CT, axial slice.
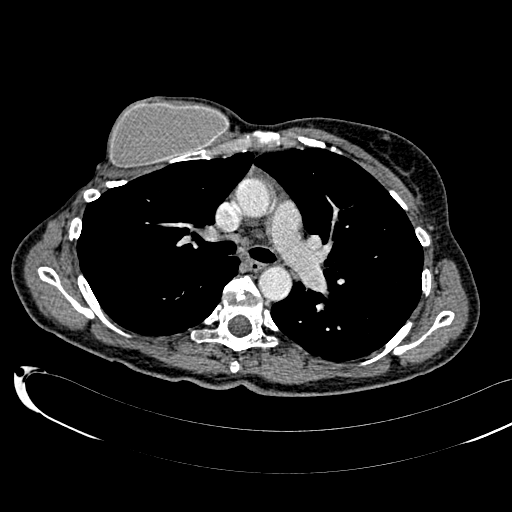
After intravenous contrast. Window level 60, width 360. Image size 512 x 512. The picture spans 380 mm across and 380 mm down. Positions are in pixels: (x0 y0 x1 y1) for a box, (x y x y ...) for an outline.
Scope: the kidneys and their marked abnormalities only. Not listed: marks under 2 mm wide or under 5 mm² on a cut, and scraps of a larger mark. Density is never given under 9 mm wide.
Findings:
The slice lies above the level of the kidneys, by about 14 cm; no kidney tissue is cut.